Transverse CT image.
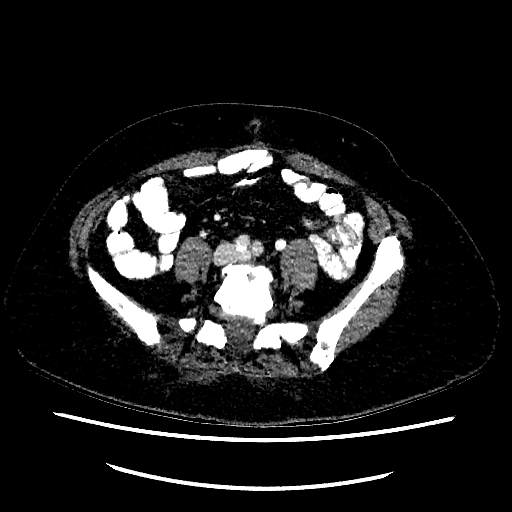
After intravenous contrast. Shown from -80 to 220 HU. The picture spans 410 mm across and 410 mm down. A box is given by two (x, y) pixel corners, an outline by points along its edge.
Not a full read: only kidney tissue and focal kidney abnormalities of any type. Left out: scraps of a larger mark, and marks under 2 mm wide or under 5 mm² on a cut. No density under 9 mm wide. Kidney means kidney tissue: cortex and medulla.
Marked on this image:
This slice is less than 3 cm below the level of the kidneys and shows no kidney.